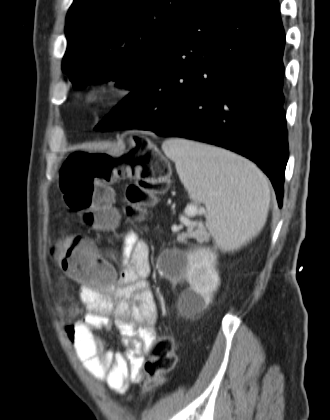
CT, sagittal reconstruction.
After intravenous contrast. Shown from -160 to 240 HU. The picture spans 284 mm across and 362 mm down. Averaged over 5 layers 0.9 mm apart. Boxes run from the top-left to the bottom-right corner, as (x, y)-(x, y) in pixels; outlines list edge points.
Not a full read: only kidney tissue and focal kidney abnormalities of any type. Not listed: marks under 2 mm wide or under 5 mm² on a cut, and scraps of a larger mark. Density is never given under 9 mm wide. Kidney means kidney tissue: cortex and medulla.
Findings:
Left kidney tissue: outline (188, 246) (211, 246) (217, 251) (219, 255) (218, 270) (221, 284) (215, 298) (211, 302) (209, 308) (206, 311) (203, 311) (204, 301) (202, 297) (198, 293) (188, 289) (188, 283) (183, 279) (185, 267) (187, 264) (185, 251).
32 x 27 mm abnormality of the left kidney, anterior part, at (156, 247)-(189, 284); average density 20 HU, hypodense to the adjacent parenchyma (95 HU). Abnormality of the left kidney, lower pole, 26 x 25 mm, at (176, 288)-(206, 319); about 15 HU inside, near water density.